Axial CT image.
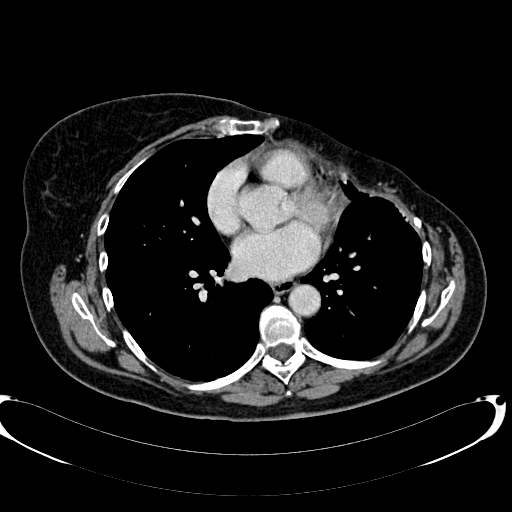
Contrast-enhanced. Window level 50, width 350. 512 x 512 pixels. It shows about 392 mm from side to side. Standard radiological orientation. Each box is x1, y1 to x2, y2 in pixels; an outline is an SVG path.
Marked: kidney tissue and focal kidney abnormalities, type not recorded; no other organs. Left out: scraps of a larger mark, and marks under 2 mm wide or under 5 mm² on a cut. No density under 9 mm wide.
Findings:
No kidney is on this slice, which lies roughly 11 cm above the level of the kidneys.